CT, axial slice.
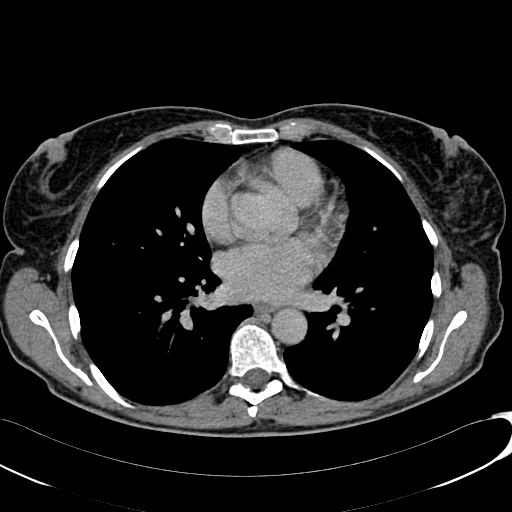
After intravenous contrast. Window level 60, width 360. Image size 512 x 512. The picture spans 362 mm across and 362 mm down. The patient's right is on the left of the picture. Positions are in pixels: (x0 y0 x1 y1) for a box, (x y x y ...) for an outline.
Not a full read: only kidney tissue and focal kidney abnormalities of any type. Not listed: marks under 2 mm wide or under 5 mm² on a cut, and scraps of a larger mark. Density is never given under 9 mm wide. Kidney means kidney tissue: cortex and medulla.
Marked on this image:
No kidney is on this slice, which lies roughly 9 cm above the level of the kidneys.